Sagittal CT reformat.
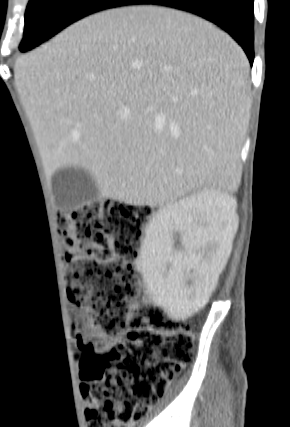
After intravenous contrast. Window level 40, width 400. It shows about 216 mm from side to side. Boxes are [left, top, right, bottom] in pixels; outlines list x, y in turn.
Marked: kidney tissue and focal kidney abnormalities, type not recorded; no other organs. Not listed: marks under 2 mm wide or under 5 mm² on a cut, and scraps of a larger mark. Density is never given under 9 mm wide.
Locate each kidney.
Right kidney tissue: [138, 187, 240, 320].
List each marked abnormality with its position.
No focal abnormality is recorded in the right kidney on this cut.